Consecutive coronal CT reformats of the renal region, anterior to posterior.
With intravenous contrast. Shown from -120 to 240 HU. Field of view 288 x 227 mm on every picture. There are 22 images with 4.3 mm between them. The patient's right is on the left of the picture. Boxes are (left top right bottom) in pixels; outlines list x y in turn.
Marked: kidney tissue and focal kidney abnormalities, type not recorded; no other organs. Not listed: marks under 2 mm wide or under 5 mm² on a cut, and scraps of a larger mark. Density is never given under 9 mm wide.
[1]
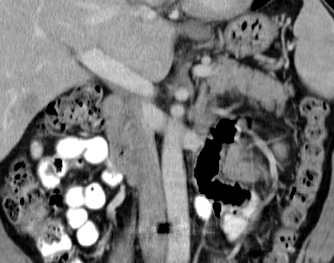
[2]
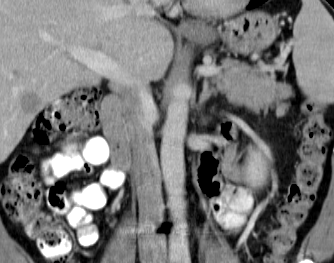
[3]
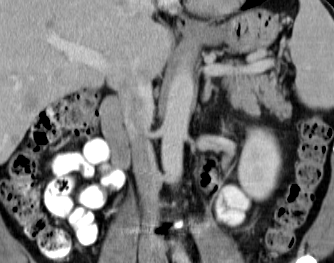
The left kidney comes into view on image 2. Image 3: left kidney (236 126 283 204). No focal lesion is marked on images 1 to 3.
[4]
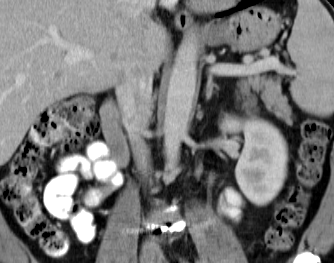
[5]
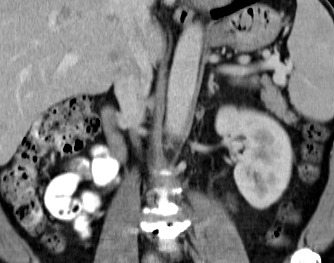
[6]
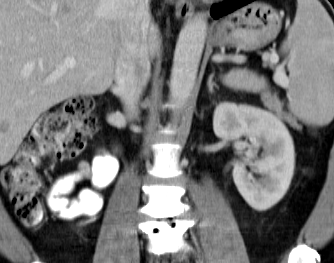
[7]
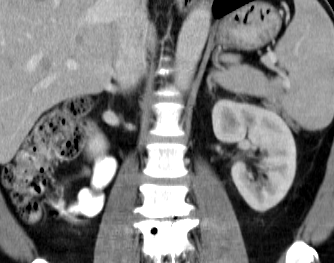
The right kidney comes into view on image 7. On image 4, left kidney (219 116 290 208). No focal lesion is marked on images 4 to 7.
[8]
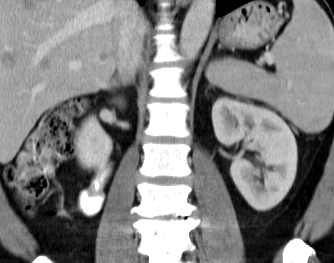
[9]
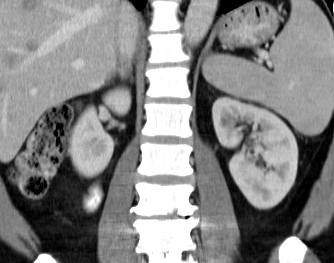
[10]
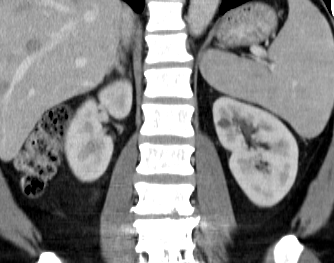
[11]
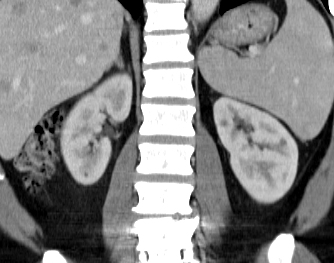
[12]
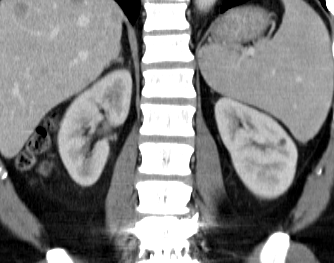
Image 11: right kidney (60 73 134 188) and left kidney (212 96 301 206). 1.2 x 1.0 cm focal lesion of the left kidney, medial upper third, seen from image 9 to 11; on image 10 it is at (216 117 232 130). 0.7 x 0.6 cm focal lesion of the left kidney, lateral middle third, seen from image 11 to 12; on image 12 it is at (278 137 288 146).
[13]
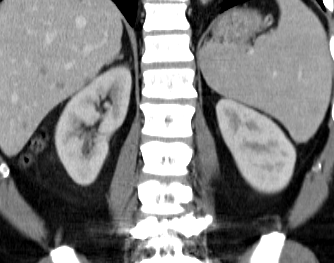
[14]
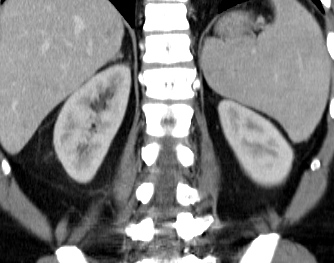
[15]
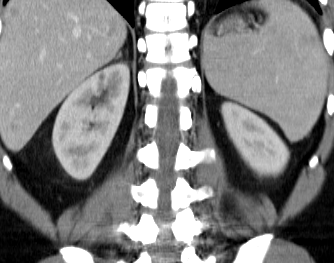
Image 14: right kidney (52 61 133 185) and left kidney (218 98 296 187). A focal lesion on the right continues beyond image 15.
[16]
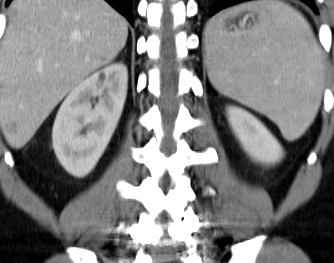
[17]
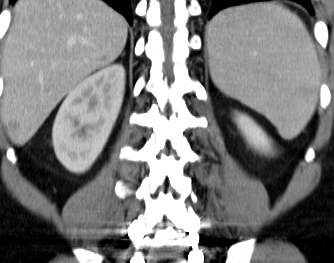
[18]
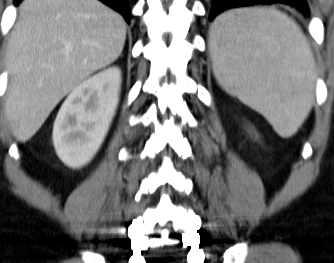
Image 17: right kidney (50 62 126 175) and left kidney (235 111 274 155). Focal lesion of the right kidney, upper third, 0.9 x 0.7 cm, seen from image 15 to 16; on image 16 it is at (97 71 107 83). The left kidney ends on image 17.
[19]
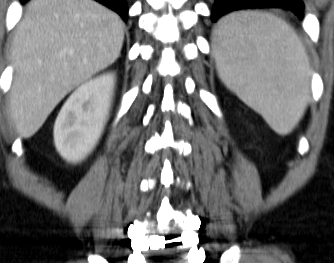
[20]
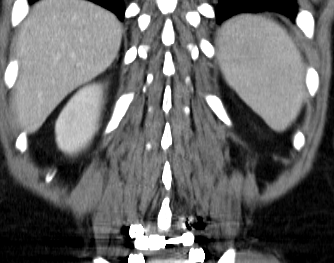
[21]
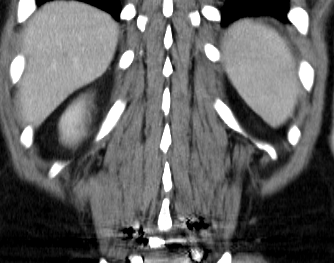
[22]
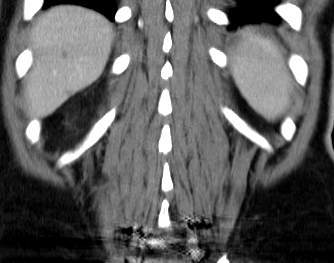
Image 20: right kidney (54 82 104 155). No focal lesion is marked on images 19 to 22. Right kidney: last seen on image 21.
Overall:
Right kidney: about 11.5 cm long, about 170 mL of kidney tissue, one marked focal lesion.
The left kidney measures about 11 cm from pole to pole (tissue volume about 200 mL), with two marked focal lesions.